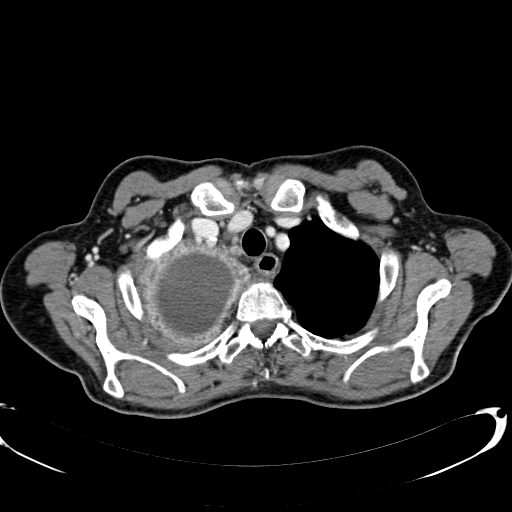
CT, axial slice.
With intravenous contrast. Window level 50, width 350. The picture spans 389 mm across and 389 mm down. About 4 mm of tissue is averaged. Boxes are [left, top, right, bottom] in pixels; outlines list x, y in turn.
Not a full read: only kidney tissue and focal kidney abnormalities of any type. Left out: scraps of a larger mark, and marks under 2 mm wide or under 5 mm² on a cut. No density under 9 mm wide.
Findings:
No kidney is on this slice, which lies roughly 25 cm above the level of the kidney.